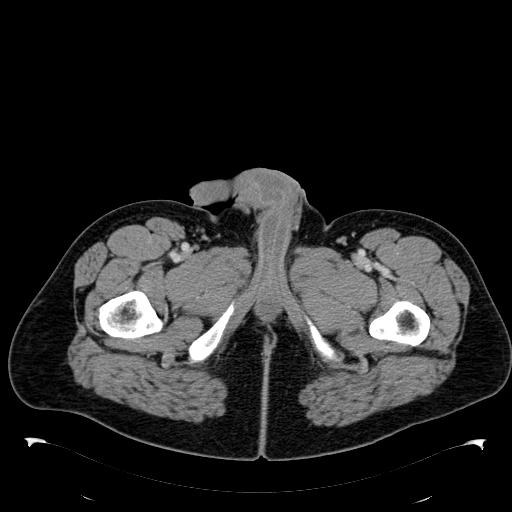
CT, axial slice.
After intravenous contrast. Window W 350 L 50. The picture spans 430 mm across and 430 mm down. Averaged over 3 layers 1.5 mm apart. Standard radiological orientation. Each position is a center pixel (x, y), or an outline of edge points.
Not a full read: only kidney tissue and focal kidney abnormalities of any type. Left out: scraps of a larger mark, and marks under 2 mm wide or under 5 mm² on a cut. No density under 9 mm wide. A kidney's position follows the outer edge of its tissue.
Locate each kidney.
No kidney is on this slice, which lies about 27 cm below the level of the kidneys.
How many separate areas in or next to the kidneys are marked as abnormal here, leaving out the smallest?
None.